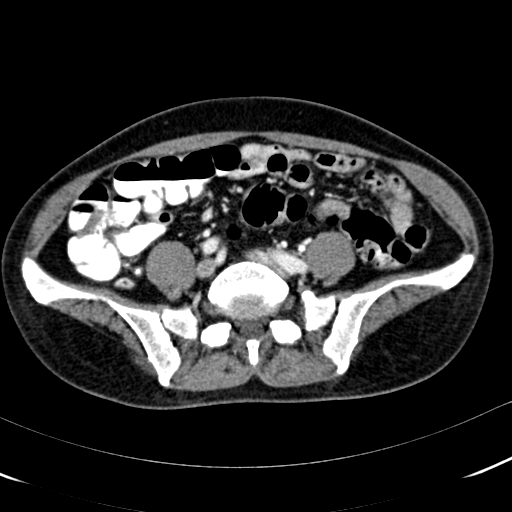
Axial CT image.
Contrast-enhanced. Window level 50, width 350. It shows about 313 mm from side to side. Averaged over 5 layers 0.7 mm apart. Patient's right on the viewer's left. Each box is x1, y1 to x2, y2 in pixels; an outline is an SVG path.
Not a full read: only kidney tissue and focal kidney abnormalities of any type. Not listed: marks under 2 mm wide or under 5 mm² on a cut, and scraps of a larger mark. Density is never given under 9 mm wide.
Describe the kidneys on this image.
No kidney is on this slice, which lies about 6 cm below the level of the kidneys.